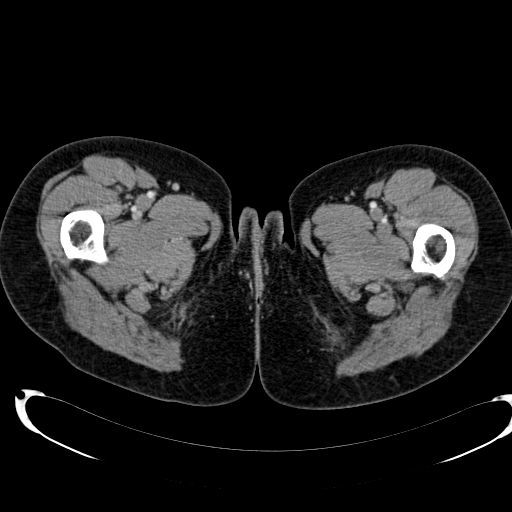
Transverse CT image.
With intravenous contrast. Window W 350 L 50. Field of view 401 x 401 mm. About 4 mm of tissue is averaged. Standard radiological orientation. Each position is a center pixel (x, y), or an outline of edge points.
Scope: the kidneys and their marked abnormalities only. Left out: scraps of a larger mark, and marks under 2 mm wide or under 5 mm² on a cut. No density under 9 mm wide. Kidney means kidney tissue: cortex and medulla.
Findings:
The slice lies below the level of the kidneys, by about 22 cm; no kidney tissue is cut.